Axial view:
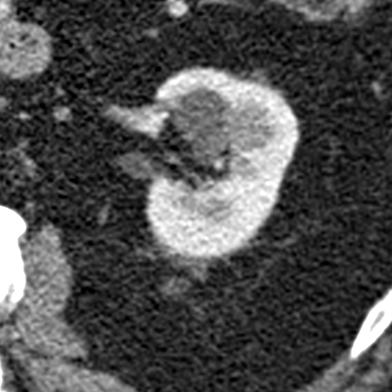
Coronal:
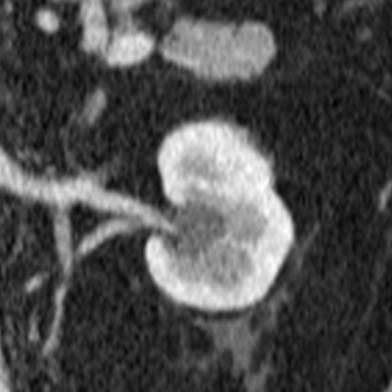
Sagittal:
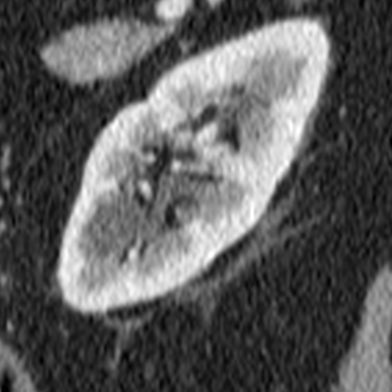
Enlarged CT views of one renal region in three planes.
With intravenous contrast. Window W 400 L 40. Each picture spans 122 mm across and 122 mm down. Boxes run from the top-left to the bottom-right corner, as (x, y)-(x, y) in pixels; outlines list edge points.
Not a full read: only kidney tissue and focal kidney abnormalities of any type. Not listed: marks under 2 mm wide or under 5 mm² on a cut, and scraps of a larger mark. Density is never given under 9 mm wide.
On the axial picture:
Left kidney tissue: outline (184, 71) (221, 71) (238, 79) (263, 82) (286, 100) (299, 132) (291, 154) (291, 159) (286, 167) (286, 175) (280, 187) (280, 195) (275, 197) (272, 211) (261, 225) (261, 230) (254, 234) (244, 245) (237, 246) (235, 251) (224, 256) (214, 256) (210, 259) (192, 259) (188, 256) (172, 253) (169, 247) (156, 236) (147, 213) (147, 194) (150, 191) (150, 177) (154, 173) (162, 173) (176, 181) (186, 182) (188, 184) (201, 184) (214, 179) (220, 179) (225, 174) (228, 166) (228, 156) (225, 151) (210, 159) (198, 159) (192, 153) (191, 141) (188, 138) (190, 133) (199, 137) (212, 137) (218, 134) (222, 127) (222, 106) (219, 100) (209, 90) (202, 87) (192, 87) (181, 97) (178, 111) (183, 121) (182, 127) (175, 125) (172, 117) (164, 109) (164, 106) (159, 101) (156, 101) (156, 91) (161, 88) (164, 82) (171, 76).
- Focal abnormality of the left kidney, anterior part, 17 mm, at (176, 85)-(224, 139); average density 15 HU, close to water in density.
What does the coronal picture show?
Left kidney tissue: outline (200, 123) (225, 124) (246, 137) (253, 148) (268, 163) (272, 187) (282, 201) (290, 219) (290, 245) (279, 270) (272, 280) (272, 285) (259, 303) (241, 311) (211, 314) (189, 306) (176, 304) (162, 288) (155, 284) (147, 261) (147, 245) (151, 235) (175, 215) (180, 216) (179, 231) (189, 235) (189, 239) (186, 241) (189, 243) (213, 243) (221, 231) (222, 221) (226, 216) (208, 200) (189, 200) (184, 203) (187, 205) (186, 209) (173, 209) (167, 197) (163, 178) (158, 169) (158, 154) (162, 142) (172, 132) (178, 131) (188, 124).
Focal abnormality of the left kidney, medial part, 16 mm, at (175, 198)-(229, 246).
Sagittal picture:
Left kidney (53, 13)-(335, 320).
- The left kidney has a focal abnormality of 20 mm, anterior lower pole, at (83, 198)-(144, 246).
Axial (176, 85)-(224, 139), coronal (175, 198)-(229, 246) and sagittal (83, 198)-(144, 246) show the same focal abnormality: left kidney, anterior lower pole, 16 mm wide, 18 mm deep and 14 mm tall on these cuts.